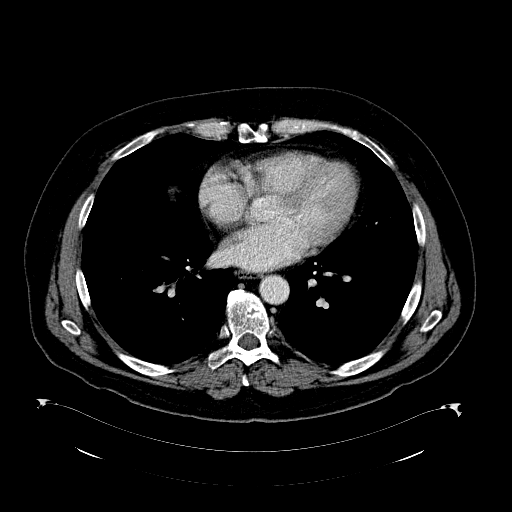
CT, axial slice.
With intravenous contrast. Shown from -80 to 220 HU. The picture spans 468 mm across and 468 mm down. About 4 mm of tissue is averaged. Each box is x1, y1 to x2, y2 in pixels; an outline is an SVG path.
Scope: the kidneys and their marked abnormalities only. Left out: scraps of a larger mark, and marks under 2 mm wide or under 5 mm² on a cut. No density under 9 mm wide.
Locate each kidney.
The slice lies above the level of the kidneys, by roughly 10 cm; no kidney tissue is cut.
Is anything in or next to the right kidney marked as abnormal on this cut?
No.
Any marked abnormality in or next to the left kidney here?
No.